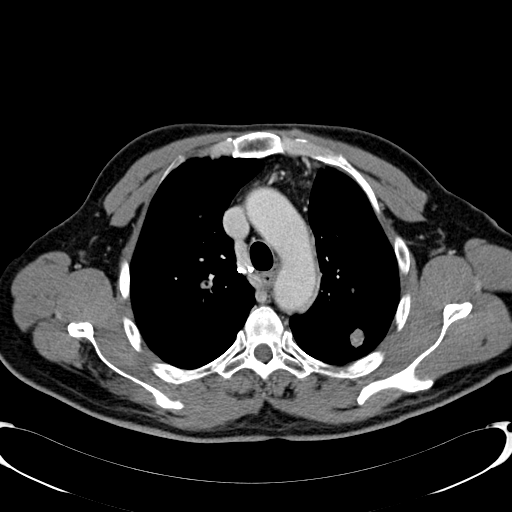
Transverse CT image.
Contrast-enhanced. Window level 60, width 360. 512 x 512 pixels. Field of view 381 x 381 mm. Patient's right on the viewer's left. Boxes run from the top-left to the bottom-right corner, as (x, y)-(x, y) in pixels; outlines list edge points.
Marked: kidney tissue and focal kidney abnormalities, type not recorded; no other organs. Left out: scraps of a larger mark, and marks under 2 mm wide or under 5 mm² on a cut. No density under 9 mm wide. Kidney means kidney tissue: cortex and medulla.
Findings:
The slice lies above the level of the kidneys, by roughly 21 cm; no kidney tissue is cut.